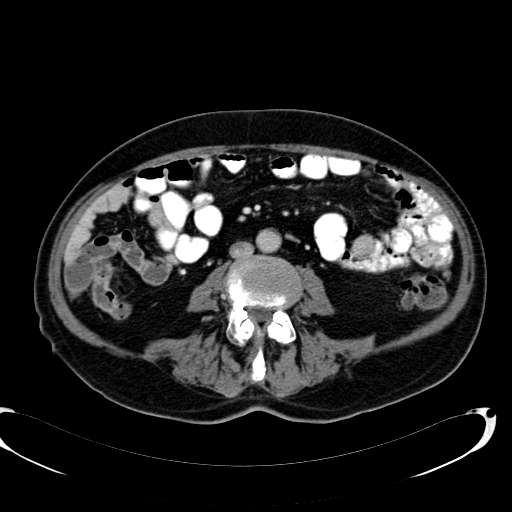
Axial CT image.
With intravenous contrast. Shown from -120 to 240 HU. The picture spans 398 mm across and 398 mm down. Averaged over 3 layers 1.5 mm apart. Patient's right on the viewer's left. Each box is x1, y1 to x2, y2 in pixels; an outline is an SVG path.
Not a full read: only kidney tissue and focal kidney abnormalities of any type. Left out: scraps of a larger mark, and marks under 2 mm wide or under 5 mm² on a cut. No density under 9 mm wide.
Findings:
The slice lies below the level of the kidneys, by less than 3 cm; no kidney tissue is cut.